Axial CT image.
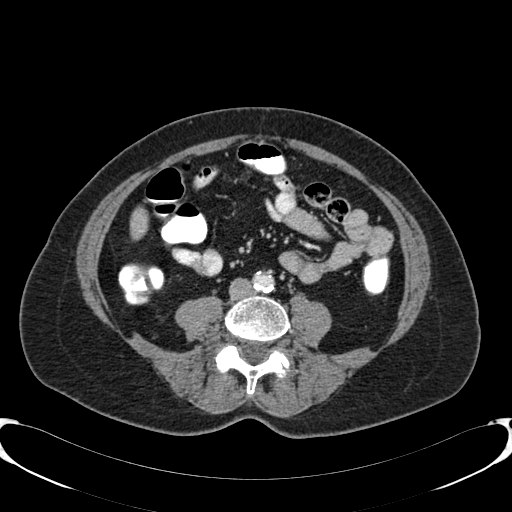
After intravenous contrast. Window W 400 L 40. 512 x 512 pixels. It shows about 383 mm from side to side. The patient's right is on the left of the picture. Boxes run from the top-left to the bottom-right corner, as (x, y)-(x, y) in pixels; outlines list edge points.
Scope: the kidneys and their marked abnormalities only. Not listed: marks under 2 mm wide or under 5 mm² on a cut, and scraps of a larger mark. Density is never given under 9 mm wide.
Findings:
The slice lies below the level of the kidneys, by less than 3 cm; no kidney tissue is cut.